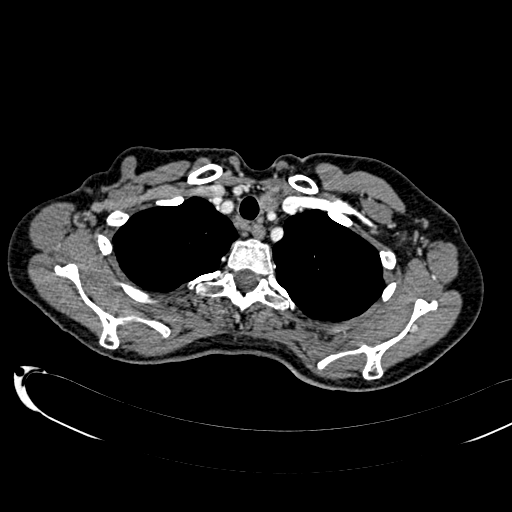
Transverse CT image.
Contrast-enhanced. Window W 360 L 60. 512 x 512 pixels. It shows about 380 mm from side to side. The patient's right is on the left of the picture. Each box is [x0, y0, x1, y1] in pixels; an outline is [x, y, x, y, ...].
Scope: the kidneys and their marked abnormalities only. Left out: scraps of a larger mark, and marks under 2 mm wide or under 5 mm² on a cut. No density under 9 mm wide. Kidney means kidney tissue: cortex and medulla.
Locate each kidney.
The slice lies above the level of the kidneys, by about 21 cm; no kidney tissue is cut.
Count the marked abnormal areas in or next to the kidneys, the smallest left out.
None.